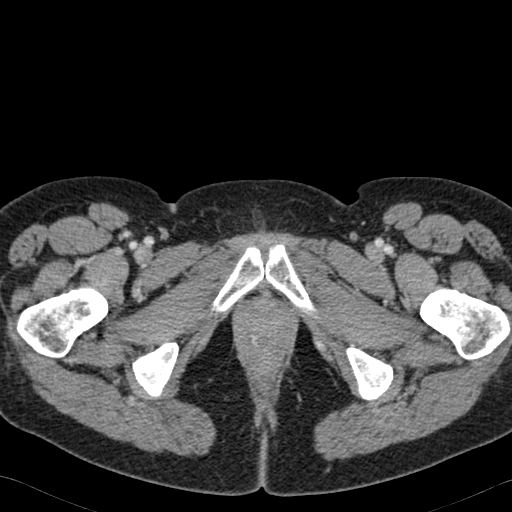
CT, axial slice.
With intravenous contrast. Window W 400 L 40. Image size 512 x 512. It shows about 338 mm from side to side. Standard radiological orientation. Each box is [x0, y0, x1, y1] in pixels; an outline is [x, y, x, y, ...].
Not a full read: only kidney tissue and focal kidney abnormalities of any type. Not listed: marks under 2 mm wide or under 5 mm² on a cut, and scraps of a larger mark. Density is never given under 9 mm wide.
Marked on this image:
The slice lies below the level of the kidneys, by roughly 20 cm; no kidney tissue is cut.